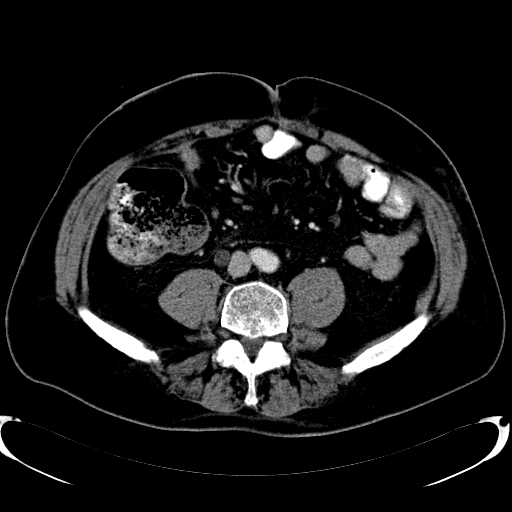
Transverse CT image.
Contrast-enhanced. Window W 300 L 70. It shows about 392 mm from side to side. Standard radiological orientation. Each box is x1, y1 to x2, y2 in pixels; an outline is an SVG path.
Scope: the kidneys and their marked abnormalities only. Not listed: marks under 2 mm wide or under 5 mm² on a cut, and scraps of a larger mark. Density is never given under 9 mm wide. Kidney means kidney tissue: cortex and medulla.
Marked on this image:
No kidney is on this slice, which lies less than 3 cm below the level of the kidneys.